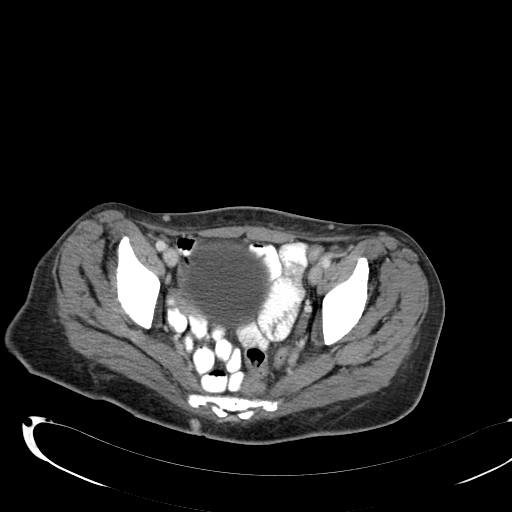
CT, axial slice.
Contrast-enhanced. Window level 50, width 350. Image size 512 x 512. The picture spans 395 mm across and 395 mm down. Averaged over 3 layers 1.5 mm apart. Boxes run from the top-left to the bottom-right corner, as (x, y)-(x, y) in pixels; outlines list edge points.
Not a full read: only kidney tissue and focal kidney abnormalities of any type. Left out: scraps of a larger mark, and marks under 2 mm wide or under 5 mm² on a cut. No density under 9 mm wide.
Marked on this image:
The slice lies below the level of the kidneys, by about 10 cm; no kidney tissue is cut.